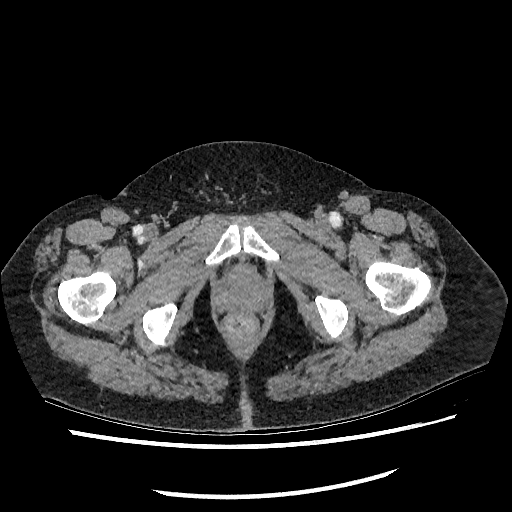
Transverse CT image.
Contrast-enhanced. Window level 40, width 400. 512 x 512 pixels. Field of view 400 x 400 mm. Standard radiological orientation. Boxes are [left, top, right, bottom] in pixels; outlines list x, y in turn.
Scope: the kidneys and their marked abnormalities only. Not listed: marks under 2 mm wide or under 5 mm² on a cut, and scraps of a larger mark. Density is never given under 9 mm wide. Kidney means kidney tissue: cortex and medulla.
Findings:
No kidney is on this slice, which lies about 17 cm below the level of the kidneys.